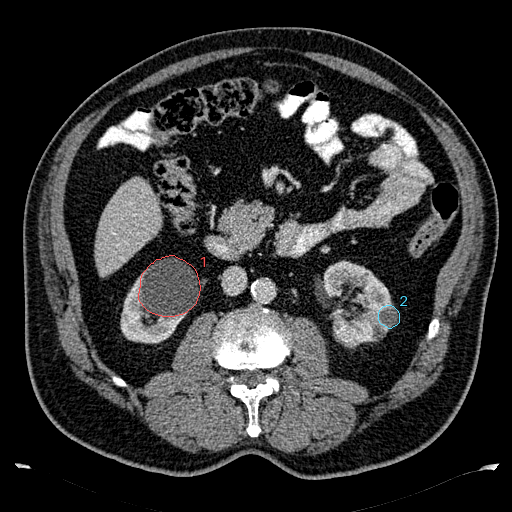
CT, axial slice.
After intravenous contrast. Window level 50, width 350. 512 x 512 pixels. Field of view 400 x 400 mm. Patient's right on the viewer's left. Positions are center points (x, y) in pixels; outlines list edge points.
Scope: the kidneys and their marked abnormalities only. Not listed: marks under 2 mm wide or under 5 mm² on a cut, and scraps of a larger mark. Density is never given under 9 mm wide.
Right kidney tissue: outline (142, 275) (143, 277) (140, 299) (144, 305) (151, 311) (144, 319) (144, 322) (147, 325) (153, 325) (157, 322) (156, 313) (163, 315) (174, 315) (187, 311) (184, 317) (177, 323) (174, 330) (166, 340) (156, 345) (148, 345) (138, 342) (134, 339) (127, 337) (121, 330) (122, 317) (124, 318) (128, 315) (125, 313) (122, 314) (126, 298); the slice crosses its lower third. Left kidney tissue: outline (344, 261) (363, 267) (368, 270) (364, 274) (365, 275) (371, 273) (376, 278) (379, 279) (387, 289) (392, 301) (392, 307) (384, 308) (380, 313) (380, 320) (382, 323) (389, 327) (388, 330) (383, 326) (378, 324) (375, 325) (372, 329) (373, 336) (375, 340) (353, 347) (340, 342) (335, 337) (334, 327) (339, 329) (340, 326) (338, 324) (334, 326) (334, 314) (341, 312) (344, 316) (351, 317) (361, 312) (366, 304) (365, 297) (361, 295) (359, 289) (353, 284) (345, 284) (343, 286) (343, 291) (340, 291) (340, 295) (336, 297) (330, 296) (328, 292) (325, 290) (324, 285) (324, 274) (328, 268) (336, 264) (337, 262), at the level of its middle third.
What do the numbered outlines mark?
1. Focal lesion of the right kidney, anteromedial part, 48 x 45 mm, average density 10 HU, near water density, lower than the kidney tissue beside it (about 90 HU).
2. 16 x 15 mm focal lesion of the left kidney, lateral part, mean about 25 HU, hypodense to the adjacent parenchyma (100 HU).
Marked but not outlined on the picture:
Focal lesion of the right kidney, at center (125, 315); smaller than 5 mm in this plane.
Focal lesion of the left kidney, at center (337, 326); smaller than 5 mm in this plane.
The left kidney has a focal lesion of 12 x 11 mm, at center (379, 332); average density 15 HU, darker than the nearby kidney tissue (about 110 HU).
Focal lesion of the left kidney, 9 x 7 mm, at center (379, 298).